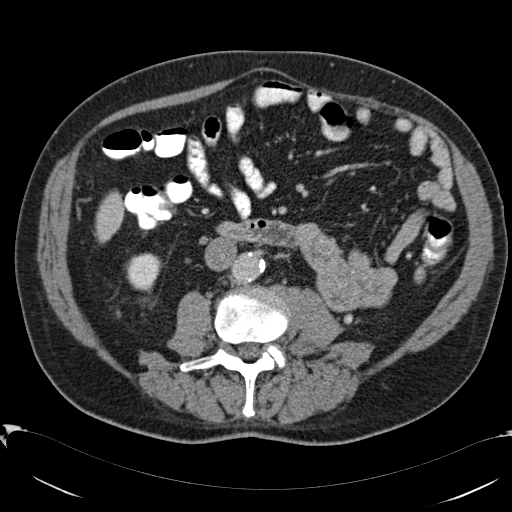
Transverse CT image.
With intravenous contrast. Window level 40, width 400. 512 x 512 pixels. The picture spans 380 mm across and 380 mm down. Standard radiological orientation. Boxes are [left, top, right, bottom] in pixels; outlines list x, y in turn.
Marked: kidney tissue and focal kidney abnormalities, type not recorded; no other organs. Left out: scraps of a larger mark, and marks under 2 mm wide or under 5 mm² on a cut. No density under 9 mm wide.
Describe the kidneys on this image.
Right kidney [126, 251, 162, 293]; the slice crosses its lower third. The left kidney is not seen on this cut.
No focal abnormality is recorded in the right kidney on this cut.